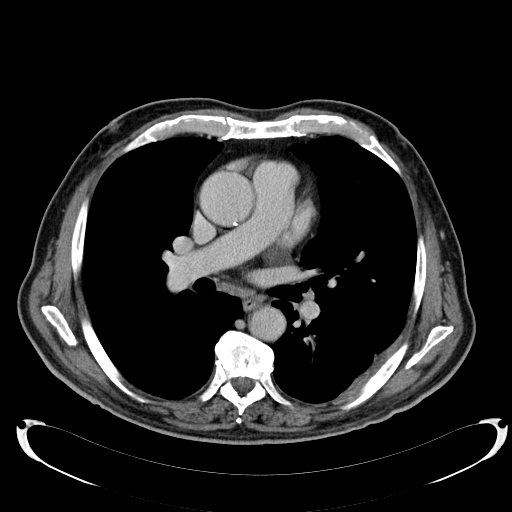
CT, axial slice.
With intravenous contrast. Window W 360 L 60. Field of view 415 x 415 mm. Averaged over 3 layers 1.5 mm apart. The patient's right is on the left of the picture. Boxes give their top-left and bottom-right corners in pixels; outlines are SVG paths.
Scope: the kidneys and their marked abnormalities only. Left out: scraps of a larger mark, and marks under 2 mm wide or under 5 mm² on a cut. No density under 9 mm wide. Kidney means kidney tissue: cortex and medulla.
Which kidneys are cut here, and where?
No kidney is on this slice, which lies roughly 18 cm above the level of the kidneys.
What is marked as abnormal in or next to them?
None.